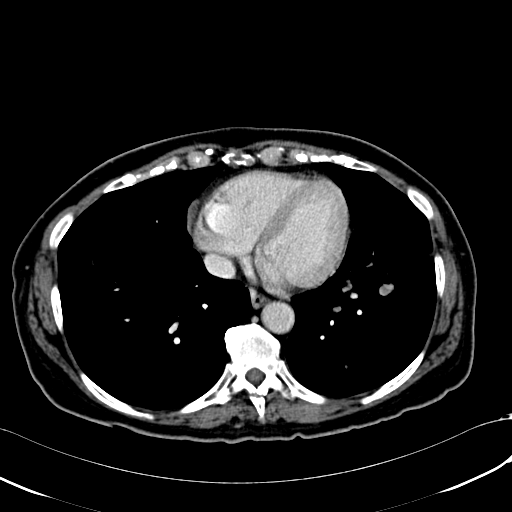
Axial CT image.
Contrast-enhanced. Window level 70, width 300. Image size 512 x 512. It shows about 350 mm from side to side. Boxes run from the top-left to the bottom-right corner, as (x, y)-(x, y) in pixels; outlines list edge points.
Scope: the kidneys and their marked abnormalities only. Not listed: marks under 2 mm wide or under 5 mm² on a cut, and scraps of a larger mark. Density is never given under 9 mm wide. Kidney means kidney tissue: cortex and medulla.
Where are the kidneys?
The slice lies above the level of the kidneys, by roughly 8 cm; no kidney tissue is cut.
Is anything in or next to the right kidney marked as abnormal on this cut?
No.
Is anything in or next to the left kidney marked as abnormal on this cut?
No.